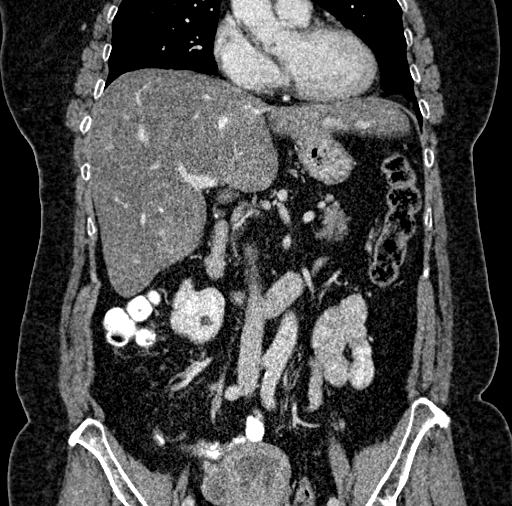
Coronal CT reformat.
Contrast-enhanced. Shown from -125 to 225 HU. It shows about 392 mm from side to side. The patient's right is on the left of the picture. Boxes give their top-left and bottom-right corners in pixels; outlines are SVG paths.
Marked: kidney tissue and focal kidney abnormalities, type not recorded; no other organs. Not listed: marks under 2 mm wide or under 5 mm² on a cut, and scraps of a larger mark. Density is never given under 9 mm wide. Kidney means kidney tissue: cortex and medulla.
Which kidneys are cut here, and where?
Right kidney tissue: outline M185 283H190L193 288L197 291H201L209 287L216 288L224 298L222 323L217 334L205 343H197L177 333L171 326V315L174 309V299L179 289Z. No left kidney on this image.
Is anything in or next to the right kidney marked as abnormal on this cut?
Yes. The right kidney has a focal abnormality of 10 x 8 mm, at x1=199 y1=314 x2=214 y2=327.
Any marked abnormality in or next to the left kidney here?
No.